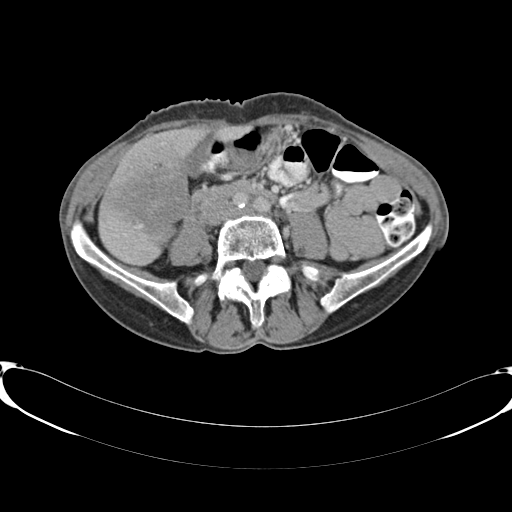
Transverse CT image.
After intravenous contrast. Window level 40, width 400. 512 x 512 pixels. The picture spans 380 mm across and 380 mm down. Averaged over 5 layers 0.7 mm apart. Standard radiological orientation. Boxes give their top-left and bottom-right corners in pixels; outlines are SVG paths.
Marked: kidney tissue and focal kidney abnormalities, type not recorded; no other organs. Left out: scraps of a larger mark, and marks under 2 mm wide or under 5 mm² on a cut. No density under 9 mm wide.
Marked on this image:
The slice lies below the level of the kidneys, by less than 3 cm; no kidney tissue is cut.